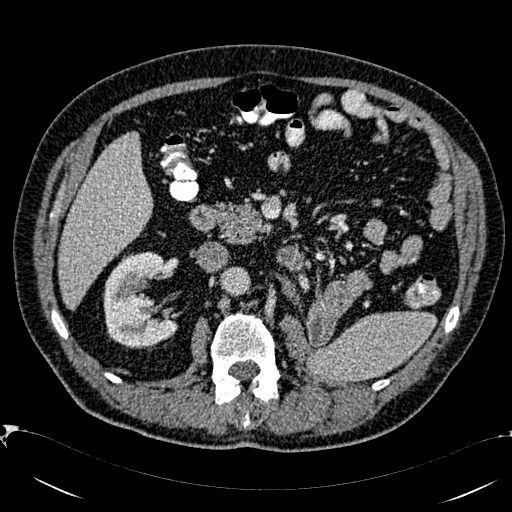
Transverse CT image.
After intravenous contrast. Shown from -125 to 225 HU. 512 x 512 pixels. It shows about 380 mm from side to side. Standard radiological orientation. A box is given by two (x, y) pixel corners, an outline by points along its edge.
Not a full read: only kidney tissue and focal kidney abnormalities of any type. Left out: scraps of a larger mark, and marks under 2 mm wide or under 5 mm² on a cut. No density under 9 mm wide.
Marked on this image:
Right kidney (102, 250)-(180, 350), cut through its interpolar region. There is no left kidney.
No focal abnormality is marked in the right kidney on this image.